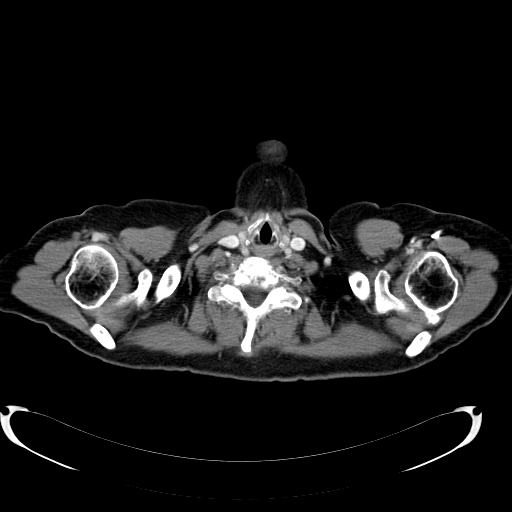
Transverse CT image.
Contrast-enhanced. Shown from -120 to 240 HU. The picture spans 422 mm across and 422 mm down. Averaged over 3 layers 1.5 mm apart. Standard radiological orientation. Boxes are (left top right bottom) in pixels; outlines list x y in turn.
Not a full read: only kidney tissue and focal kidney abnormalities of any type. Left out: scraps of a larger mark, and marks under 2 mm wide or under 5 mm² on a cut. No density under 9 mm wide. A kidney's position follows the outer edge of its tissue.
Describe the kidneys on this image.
The slice lies above the level of the kidneys, by roughly 24 cm; no kidney tissue is cut.